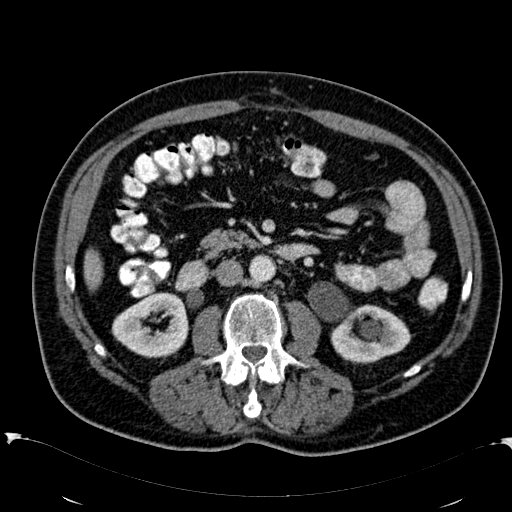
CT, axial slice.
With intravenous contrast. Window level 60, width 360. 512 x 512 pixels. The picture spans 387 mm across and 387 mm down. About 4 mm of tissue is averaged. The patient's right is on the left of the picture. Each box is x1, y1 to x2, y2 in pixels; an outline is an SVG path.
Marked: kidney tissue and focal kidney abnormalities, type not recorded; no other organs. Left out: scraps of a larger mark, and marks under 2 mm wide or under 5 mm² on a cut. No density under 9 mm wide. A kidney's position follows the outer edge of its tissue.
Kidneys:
Right kidney tissue: outline M156 293H168L175 295L182 301L186 312L188 334L184 344L176 352L165 356L144 357L142 355L137 354L114 337L113 322L115 318L124 311L141 302L150 295Z. Left kidney tissue: outline M364 306L380 307L397 316L409 329V344L402 351L395 353L394 355L382 358L374 362L366 363L347 360L336 352L332 344L333 331L351 319V332L353 336L360 341L371 343L378 340L383 334L384 328L376 320L369 316H354L361 307Z.
No focal abnormality is marked in either kidney on this image.